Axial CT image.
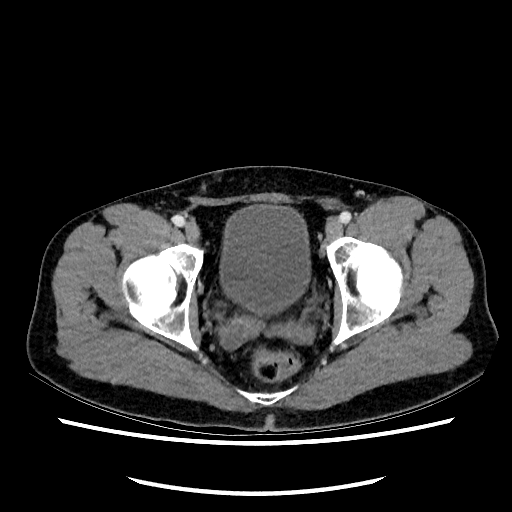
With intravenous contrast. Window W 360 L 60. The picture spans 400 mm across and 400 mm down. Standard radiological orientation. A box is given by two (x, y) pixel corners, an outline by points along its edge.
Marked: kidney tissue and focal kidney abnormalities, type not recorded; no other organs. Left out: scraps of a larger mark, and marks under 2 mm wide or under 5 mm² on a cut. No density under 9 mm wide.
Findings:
This slice is about 17 cm below the level of the kidneys and shows no kidney.